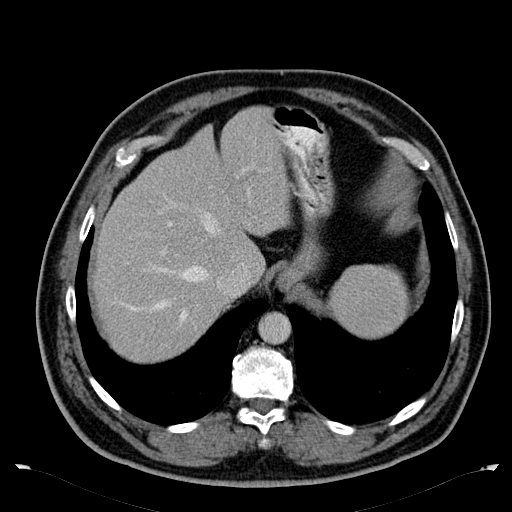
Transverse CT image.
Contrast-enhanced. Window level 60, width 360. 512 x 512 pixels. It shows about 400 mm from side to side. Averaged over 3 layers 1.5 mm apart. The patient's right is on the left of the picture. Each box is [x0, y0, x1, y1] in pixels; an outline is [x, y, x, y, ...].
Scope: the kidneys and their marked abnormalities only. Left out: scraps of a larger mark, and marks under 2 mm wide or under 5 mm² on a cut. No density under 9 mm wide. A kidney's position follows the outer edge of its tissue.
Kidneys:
The slice lies above the level of the kidneys, by roughly 3 cm; no kidney tissue is cut.